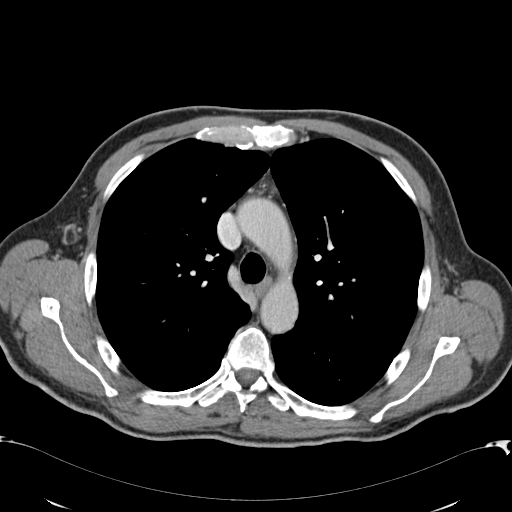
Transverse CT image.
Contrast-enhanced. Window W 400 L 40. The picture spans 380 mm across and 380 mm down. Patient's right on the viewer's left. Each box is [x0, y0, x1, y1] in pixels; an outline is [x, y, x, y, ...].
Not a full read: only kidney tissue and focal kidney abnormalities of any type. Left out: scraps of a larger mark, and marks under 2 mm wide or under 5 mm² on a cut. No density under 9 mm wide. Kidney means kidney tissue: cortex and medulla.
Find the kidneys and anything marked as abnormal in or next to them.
This slice is roughly 17 cm above the level of the kidneys and shows no kidney.